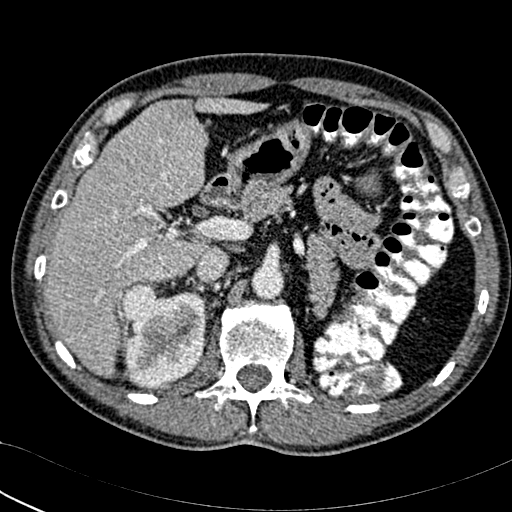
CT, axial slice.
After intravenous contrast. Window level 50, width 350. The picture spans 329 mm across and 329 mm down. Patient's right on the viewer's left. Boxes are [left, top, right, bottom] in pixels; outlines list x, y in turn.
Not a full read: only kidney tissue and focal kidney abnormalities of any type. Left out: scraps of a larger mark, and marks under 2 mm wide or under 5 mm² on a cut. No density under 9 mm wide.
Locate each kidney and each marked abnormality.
Right kidney tissue: [121, 284, 206, 390], at the level of its upper pole. There is no left kidney.